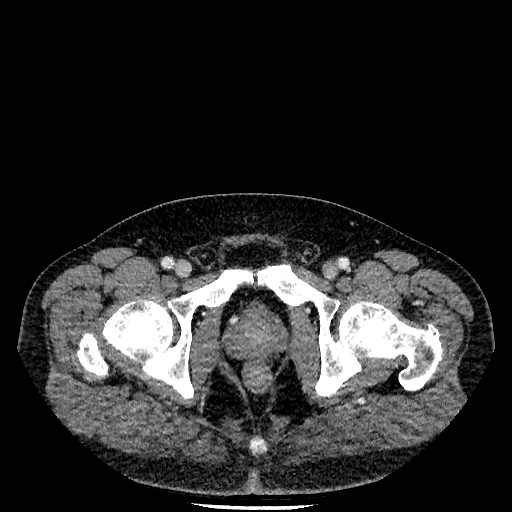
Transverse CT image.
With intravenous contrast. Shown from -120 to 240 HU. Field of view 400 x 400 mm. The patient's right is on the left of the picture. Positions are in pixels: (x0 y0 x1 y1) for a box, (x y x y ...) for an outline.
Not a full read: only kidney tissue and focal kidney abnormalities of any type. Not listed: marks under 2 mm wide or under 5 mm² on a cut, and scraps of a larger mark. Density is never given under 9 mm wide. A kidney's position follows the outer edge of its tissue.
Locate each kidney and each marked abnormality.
No kidney is on this slice, which lies about 17 cm below the level of the kidney.